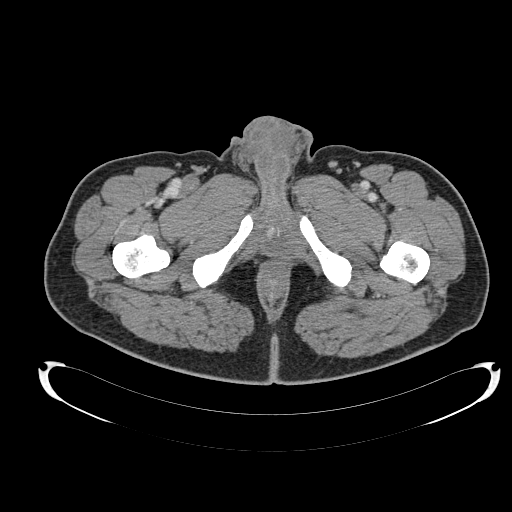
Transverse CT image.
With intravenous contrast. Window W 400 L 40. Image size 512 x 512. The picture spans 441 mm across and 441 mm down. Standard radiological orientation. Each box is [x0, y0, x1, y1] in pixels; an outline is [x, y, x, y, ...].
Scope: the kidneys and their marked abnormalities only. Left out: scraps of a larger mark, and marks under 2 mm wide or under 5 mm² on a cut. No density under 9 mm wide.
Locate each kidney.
This slice is roughly 22 cm below the level of the kidneys and shows no kidney.
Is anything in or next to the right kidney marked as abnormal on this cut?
No.
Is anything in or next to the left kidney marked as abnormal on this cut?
No.